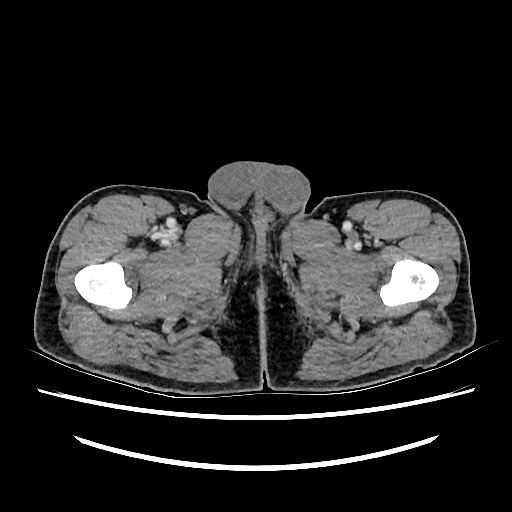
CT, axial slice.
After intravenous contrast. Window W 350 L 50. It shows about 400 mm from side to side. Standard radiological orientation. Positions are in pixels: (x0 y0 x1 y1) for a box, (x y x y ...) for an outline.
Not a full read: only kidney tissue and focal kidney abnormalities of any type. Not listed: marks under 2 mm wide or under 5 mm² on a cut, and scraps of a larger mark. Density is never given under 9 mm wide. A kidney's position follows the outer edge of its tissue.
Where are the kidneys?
The slice lies below the level of the kidneys, by about 24 cm; no kidney tissue is cut.
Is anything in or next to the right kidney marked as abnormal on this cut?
No.
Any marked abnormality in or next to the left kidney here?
No.